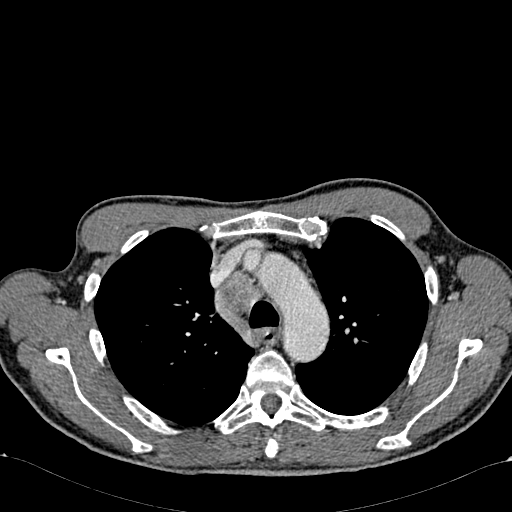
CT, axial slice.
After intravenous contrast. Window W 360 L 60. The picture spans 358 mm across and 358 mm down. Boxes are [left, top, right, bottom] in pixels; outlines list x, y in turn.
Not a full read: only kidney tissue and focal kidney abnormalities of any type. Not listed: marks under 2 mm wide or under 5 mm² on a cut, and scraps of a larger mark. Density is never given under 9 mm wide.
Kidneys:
The slice lies above the level of the kidney, by roughly 20 cm; no kidney tissue is cut.